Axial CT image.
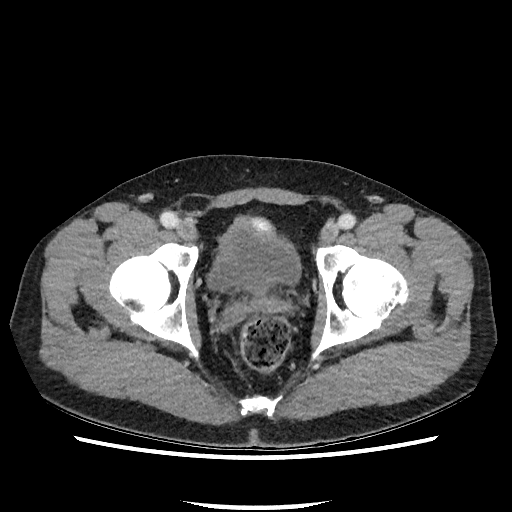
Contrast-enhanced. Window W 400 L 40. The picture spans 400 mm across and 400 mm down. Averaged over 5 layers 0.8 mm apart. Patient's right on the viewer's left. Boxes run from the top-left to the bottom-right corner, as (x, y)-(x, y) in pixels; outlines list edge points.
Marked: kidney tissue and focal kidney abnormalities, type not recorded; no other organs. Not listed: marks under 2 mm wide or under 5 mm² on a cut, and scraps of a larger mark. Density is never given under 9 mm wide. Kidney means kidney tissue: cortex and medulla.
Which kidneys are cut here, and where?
No kidney is on this slice, which lies roughly 18 cm below the level of the kidneys.
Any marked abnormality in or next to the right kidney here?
No.
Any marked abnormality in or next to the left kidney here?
No.